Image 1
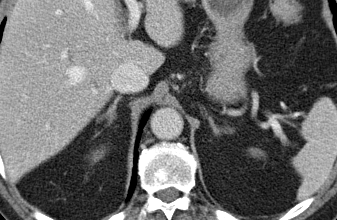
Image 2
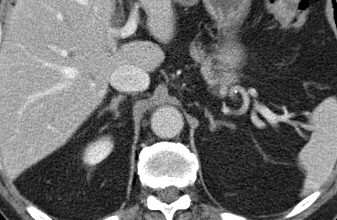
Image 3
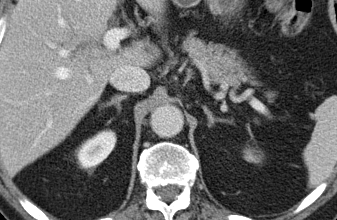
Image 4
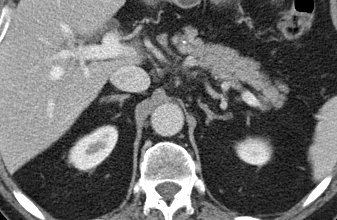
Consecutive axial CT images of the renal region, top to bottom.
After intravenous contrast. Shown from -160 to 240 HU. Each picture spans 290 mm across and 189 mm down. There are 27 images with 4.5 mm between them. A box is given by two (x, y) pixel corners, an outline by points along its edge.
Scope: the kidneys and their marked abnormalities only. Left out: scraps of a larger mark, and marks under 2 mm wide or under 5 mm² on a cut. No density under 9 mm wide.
Right kidney: first seen on image 2. Left kidney: first seen on image 3. No lesion is marked on images 1 to 4.
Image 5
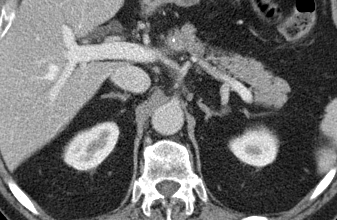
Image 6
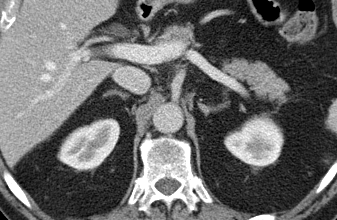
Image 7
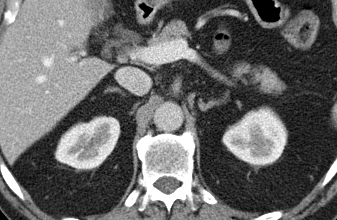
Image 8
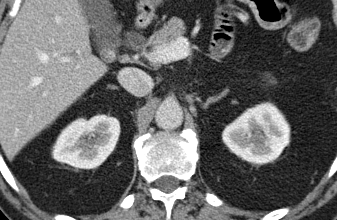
Image 6: right kidney (57, 117)-(122, 172) and left kidney (222, 114)-(285, 169). No lesion is marked on images 5 to 8.
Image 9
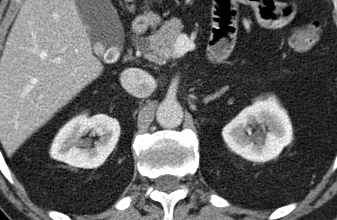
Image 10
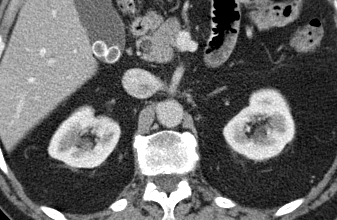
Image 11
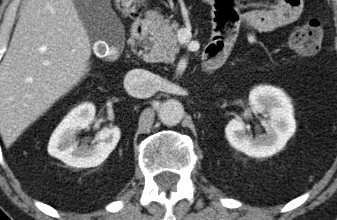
On image 10, right kidney (47, 104)-(123, 170) and left kidney (222, 87)-(297, 162). No lesion is marked on images 9 to 11.
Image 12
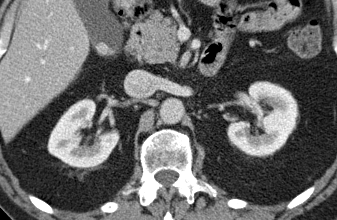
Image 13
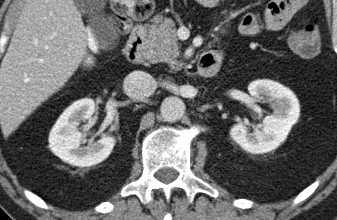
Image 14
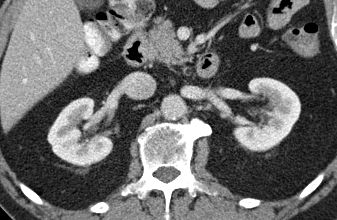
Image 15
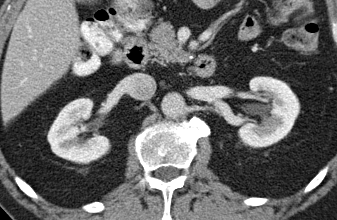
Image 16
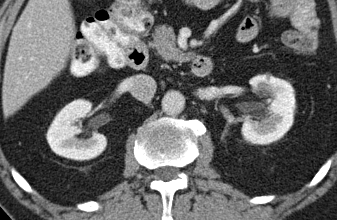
Image 15: right kidney (46, 96)-(111, 165) and left kidney (236, 74)-(302, 149). A lesion on the left continues beyond image 16.
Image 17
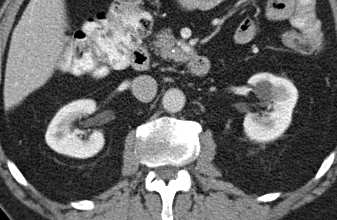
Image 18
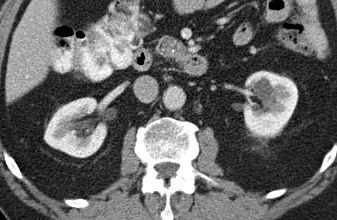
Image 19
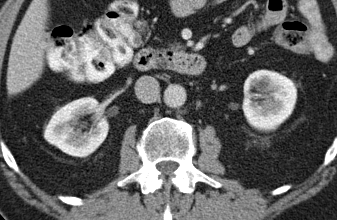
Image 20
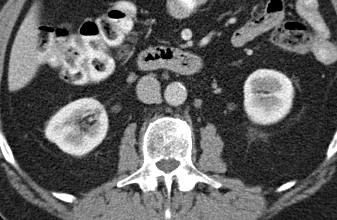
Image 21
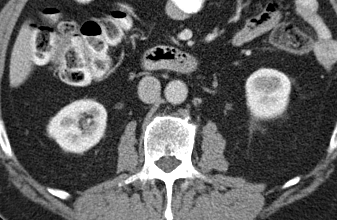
On image 18, right kidney (42, 96)-(109, 159) and left kidney outline (257, 71) (269, 71) (270, 73) (287, 77) (294, 82) (298, 91) (298, 100) (295, 109) (287, 124) (282, 128) (278, 134) (268, 136) (267, 138) (264, 136) (258, 136) (253, 134) (250, 131) (250, 129) (246, 126) (244, 118) (244, 105) (251, 101) (253, 103) (253, 108) (255, 110) (264, 109) (264, 101) (259, 98) (256, 93) (264, 95) (269, 91) (271, 87) (269, 81) (265, 78) (257, 83) (255, 90) (246, 87) (245, 83) (247, 78) (252, 74) (256, 73). Lesion of the left kidney, anterior lower third, 17 x 16 mm, seen from image 16 to 18; on image 17 it is at (254, 80)-(274, 99); attenuation near 10 HU, near water density.
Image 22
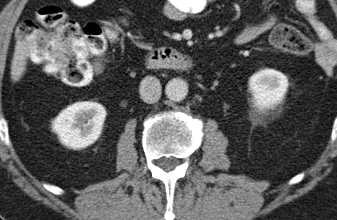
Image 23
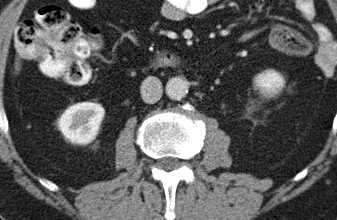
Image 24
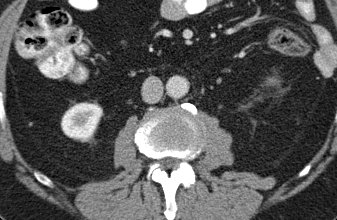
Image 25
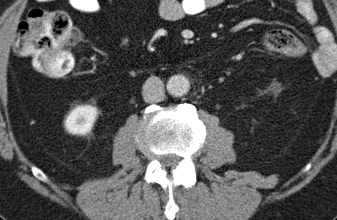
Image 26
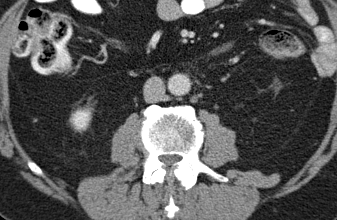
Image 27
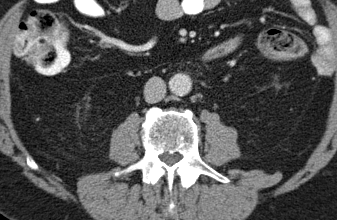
No lesion is marked on images 22 to 27. The left kidney ends on image 23. Right kidney: last seen on image 26.
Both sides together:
The right kidney measures about 12 cm from pole to pole (tissue volume about 160 mL), with no marked lesions.
The left kidney measures about 12 cm from pole to pole (tissue volume about 150 mL), with one marked lesion.